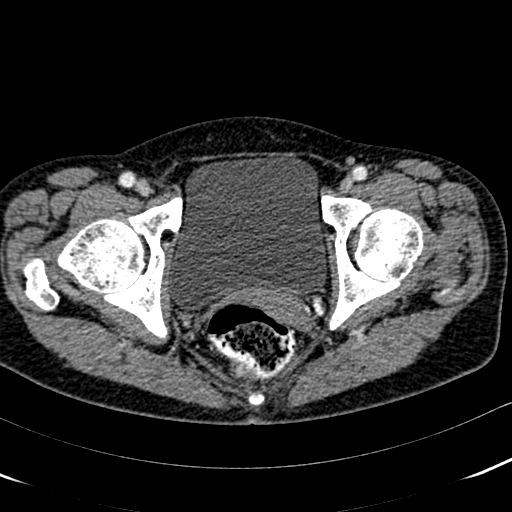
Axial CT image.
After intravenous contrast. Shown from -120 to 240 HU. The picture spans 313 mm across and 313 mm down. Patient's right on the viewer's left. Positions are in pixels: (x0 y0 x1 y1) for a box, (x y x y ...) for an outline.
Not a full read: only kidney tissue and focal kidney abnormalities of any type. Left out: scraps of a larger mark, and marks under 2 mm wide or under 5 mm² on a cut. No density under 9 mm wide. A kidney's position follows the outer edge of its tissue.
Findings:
No kidney is on this slice, which lies roughly 17 cm below the level of the kidneys.